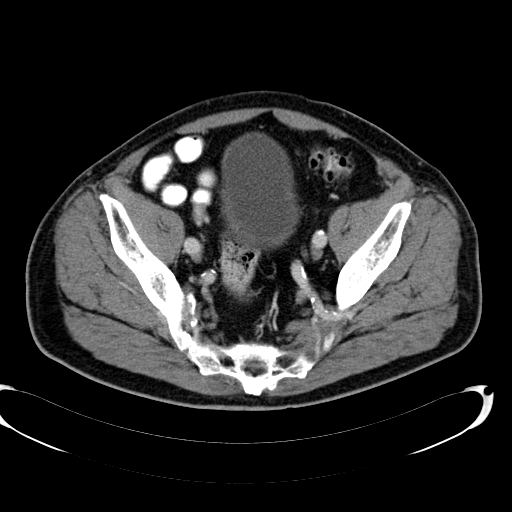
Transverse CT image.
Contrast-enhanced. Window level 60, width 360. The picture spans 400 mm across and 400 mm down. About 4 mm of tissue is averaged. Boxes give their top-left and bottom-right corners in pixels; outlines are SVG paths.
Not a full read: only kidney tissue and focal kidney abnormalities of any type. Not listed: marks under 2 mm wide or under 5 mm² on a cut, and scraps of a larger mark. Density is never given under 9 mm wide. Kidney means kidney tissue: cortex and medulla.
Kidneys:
This slice is roughly 11 cm below the level of the kidney and shows no kidney.